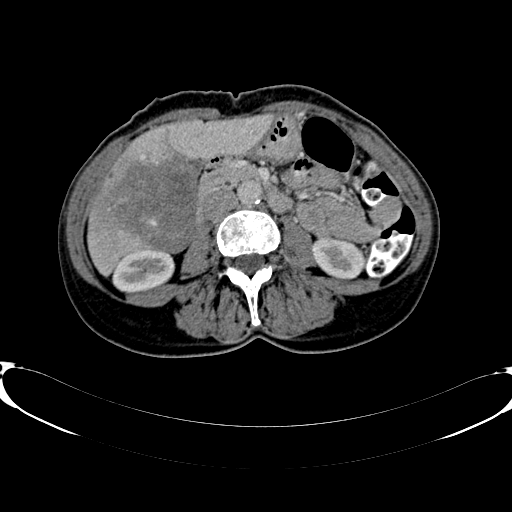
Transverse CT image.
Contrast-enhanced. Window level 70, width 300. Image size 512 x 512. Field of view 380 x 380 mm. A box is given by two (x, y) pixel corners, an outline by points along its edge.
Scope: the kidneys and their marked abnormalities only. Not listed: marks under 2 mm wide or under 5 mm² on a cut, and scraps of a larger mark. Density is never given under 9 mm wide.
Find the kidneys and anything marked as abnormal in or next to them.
Right kidney tissue: (111, 249)-(176, 294), cut through its lower pole. Left kidney (312, 236)-(367, 281); the slice crosses its lower pole.
No focal abnormality is marked in either kidney on this image.